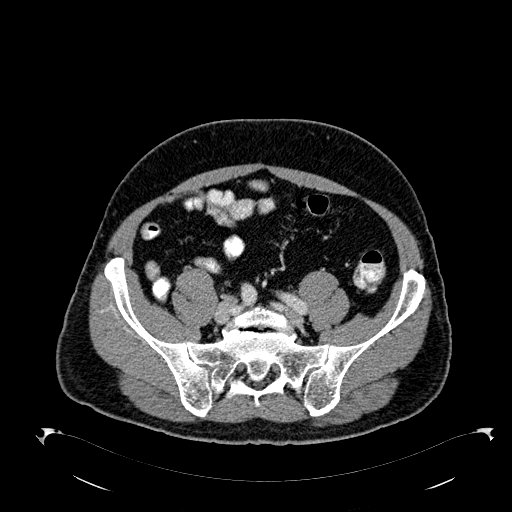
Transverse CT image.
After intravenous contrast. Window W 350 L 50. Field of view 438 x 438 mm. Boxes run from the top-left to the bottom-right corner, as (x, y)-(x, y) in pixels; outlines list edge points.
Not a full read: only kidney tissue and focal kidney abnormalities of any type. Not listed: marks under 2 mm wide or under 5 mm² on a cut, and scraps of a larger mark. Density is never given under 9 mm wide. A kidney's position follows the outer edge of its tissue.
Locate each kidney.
The slice lies below the level of the kidneys, by roughly 6 cm; no kidney tissue is cut.
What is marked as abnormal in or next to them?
None.